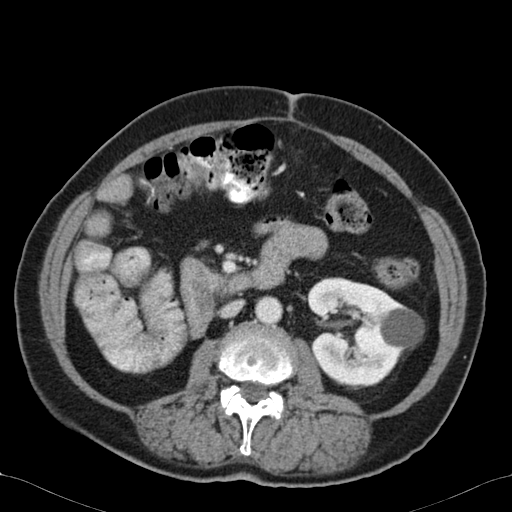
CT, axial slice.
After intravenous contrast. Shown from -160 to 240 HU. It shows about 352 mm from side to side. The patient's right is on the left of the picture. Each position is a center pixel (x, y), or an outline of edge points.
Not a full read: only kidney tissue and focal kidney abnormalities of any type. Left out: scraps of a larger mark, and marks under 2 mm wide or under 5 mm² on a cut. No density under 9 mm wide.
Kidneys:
The right kidney is absent. Left kidney tissue: outline (330, 278) (343, 278) (353, 282) (381, 289) (401, 307) (390, 311) (387, 315) (383, 316) (380, 321) (380, 331) (384, 340) (391, 346) (400, 347) (403, 349) (390, 372) (376, 384) (347, 385) (337, 382) (322, 369) (313, 353) (313, 341) (314, 342) (319, 336) (328, 332) (345, 338) (351, 345) (355, 344) (356, 348) (357, 343) (357, 332) (360, 327) (367, 321) (366, 315) (362, 310) (356, 306) (344, 302) (340, 303) (334, 307) (327, 314) (327, 316) (317, 315) (309, 307) (308, 295) (310, 294) (311, 290) (320, 282); the slice crosses its mid portion.
32 by 29 mm focal lesion of the left kidney, lateral part, outline (404, 306) (420, 315) (425, 322) (426, 331) (424, 337) (419, 343) (413, 347) (402, 349) (399, 347) (390, 346) (384, 341) (380, 332) (380, 320) (381, 317) (386, 315) (389, 311) (397, 308) (402, 308); about 5 HU inside, near water density, hypodense to the adjacent parenchyma (180 HU).